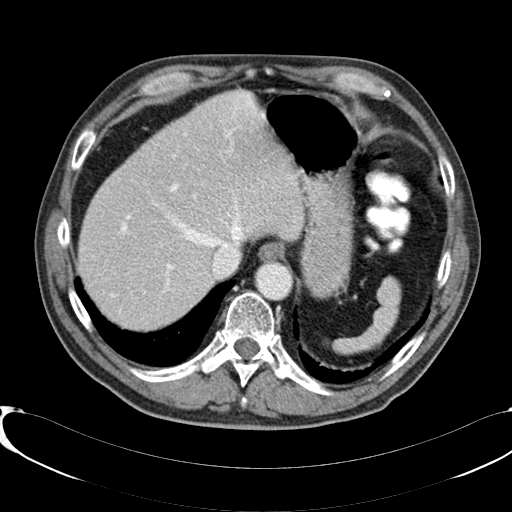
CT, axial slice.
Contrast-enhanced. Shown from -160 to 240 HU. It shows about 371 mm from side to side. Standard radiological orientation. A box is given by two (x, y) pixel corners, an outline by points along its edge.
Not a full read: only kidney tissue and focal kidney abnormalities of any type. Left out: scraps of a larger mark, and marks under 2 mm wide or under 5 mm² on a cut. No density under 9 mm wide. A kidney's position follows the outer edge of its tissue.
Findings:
The slice lies above the level of the kidneys, by roughly 5 cm; no kidney tissue is cut.